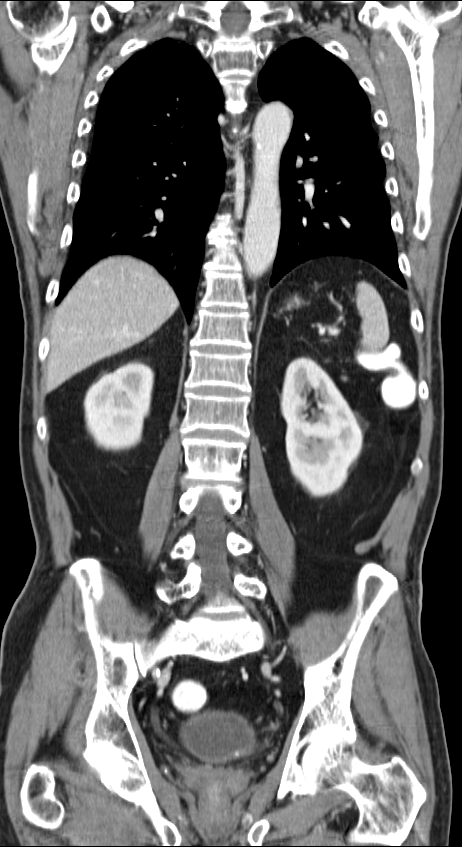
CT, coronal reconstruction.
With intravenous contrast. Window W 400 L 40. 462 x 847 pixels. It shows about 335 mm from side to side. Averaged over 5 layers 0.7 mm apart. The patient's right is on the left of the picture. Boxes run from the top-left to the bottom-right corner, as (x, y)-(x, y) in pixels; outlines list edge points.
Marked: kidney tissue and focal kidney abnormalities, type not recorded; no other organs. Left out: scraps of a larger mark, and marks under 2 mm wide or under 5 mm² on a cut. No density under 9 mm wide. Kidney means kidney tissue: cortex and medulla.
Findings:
The right renal parenchyma is at (83, 359)-(155, 453). Left kidney (279, 356)-(364, 498).
No lesion is recorded in either kidney on this cut.